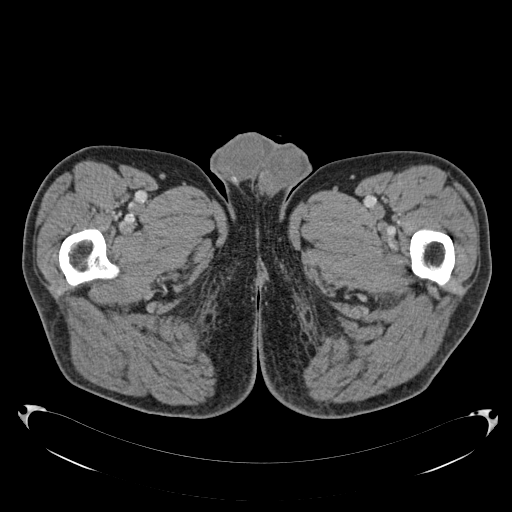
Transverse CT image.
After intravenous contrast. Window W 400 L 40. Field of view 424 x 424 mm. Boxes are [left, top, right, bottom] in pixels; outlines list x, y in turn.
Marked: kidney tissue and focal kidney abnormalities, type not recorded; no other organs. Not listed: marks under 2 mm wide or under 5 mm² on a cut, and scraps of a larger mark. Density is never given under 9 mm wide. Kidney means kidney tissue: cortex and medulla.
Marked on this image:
The slice lies below the level of the kidney, by about 27 cm; no kidney tissue is cut.